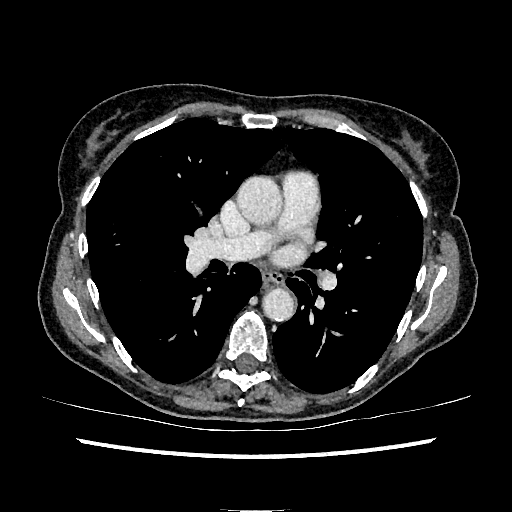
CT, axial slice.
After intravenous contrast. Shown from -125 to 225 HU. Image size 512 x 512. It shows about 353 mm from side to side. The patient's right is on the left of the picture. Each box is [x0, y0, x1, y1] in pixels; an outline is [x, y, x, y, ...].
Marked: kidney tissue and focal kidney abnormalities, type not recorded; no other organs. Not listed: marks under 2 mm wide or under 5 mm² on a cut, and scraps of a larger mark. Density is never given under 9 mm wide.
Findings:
No kidney is on this slice, which lies roughly 14 cm above the level of the kidneys.